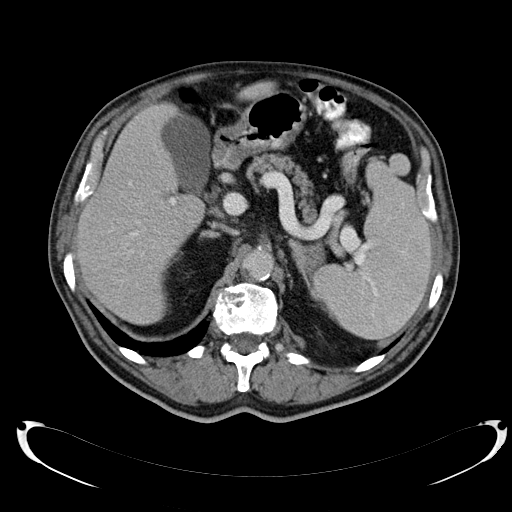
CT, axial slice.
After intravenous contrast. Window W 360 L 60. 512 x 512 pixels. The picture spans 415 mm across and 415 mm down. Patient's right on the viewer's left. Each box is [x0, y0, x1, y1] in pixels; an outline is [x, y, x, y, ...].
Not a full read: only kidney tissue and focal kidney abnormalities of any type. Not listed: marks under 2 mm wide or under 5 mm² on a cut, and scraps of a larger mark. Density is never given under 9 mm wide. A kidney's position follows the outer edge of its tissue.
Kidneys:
The slice lies above the level of the kidneys, by less than 3 cm; no kidney tissue is cut.